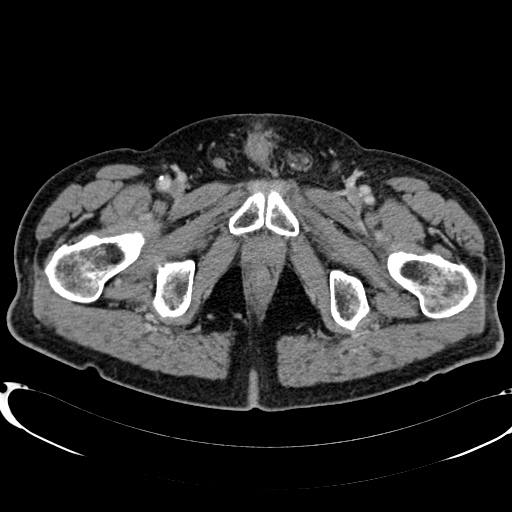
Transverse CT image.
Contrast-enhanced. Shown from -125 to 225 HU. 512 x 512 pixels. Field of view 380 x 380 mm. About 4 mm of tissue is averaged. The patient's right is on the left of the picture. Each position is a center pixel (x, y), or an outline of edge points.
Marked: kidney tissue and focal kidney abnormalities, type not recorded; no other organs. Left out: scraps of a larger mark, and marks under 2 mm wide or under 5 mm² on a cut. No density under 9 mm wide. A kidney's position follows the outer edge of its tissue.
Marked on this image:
No kidney is on this slice, which lies about 18 cm below the level of the kidney.